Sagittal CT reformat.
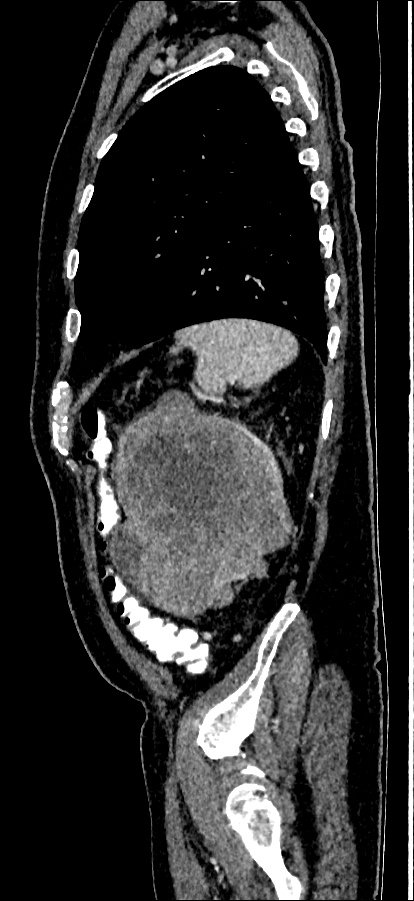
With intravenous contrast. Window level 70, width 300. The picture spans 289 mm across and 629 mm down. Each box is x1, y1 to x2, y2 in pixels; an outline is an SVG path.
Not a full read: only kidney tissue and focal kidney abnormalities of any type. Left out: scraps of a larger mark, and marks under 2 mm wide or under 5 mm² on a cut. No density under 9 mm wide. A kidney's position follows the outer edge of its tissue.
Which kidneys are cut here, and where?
Left kidney tissue: outline M234 423H241L259 439L263 440L272 449L274 457L273 458L270 457V454L264 451V447L260 443H257L253 441L245 432L239 429H235L233 427Z.
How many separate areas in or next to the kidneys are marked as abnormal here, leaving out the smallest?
One.
157 x 129 mm focal abnormality of the left kidney, outline M171 391L184 392L196 404L198 410L204 415L223 416L230 419L235 422V428L245 431L255 441L260 442L264 446V450L269 452L271 455H270L276 460L285 493L287 508L290 510L291 514V531L287 541L279 549L266 554L260 561L262 563H267L266 573L264 576L261 578H257L253 575L237 577L231 582L228 587V588L231 589L234 598L229 604L219 609H206L204 613L193 616H178L155 606L120 575L114 563L113 557L109 553L111 535L122 525L126 517L123 509L119 506L116 496L117 468L115 465L118 462L119 442L127 431V427L130 424L142 418L150 416L158 407L162 396L167 392Z; mean about 55 HU, lower than the kidney tissue beside it (about 80 HU).